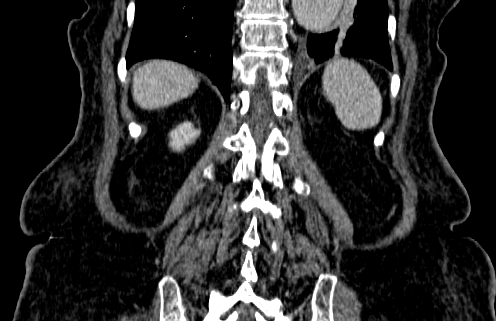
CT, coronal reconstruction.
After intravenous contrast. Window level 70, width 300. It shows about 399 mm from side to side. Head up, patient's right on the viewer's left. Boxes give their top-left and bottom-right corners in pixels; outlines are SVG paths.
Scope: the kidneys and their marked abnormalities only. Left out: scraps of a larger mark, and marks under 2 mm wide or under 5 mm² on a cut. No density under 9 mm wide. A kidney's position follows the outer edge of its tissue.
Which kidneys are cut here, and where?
Right kidney tissue: outline M180 123H191L197 129H200V134L197 138L192 142L187 144L180 151H172L170 147V137L169 135L170 131L179 125Z. No left kidney on this image.
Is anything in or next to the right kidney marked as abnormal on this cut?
None to list on this cut.
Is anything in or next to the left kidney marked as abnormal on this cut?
No.